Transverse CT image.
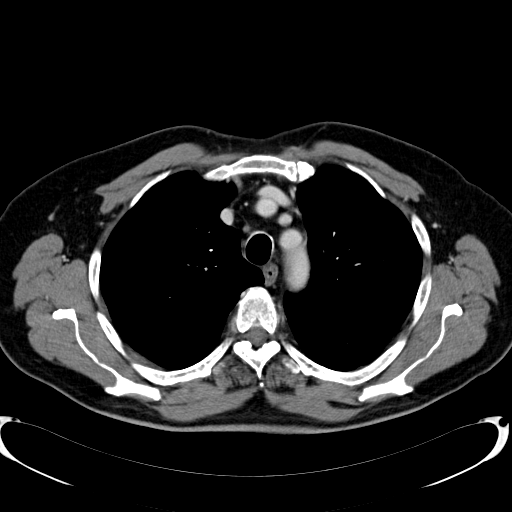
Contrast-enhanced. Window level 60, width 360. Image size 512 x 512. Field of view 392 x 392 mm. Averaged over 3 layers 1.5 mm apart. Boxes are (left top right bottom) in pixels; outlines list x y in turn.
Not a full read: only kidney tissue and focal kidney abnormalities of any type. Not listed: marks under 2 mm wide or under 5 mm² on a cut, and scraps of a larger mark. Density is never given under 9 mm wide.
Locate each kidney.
This slice is roughly 21 cm above the level of the kidneys and shows no kidney.
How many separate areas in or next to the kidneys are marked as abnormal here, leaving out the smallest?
None.